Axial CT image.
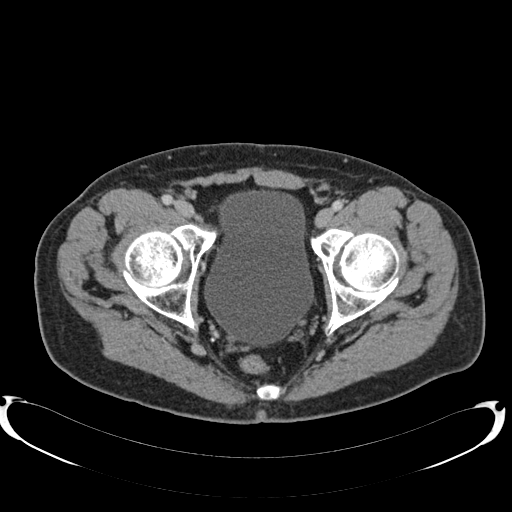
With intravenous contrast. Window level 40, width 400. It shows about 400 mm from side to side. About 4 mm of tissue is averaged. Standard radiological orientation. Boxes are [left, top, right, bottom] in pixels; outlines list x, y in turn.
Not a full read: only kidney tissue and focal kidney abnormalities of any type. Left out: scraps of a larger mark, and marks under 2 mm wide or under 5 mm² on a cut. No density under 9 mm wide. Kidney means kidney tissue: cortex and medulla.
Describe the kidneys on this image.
This slice is about 16 cm below the level of the kidneys and shows no kidney.